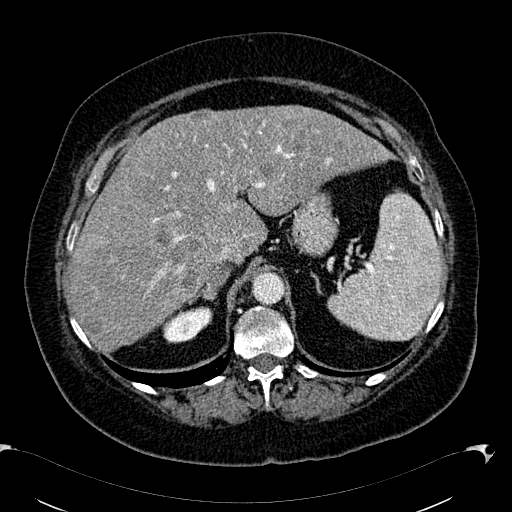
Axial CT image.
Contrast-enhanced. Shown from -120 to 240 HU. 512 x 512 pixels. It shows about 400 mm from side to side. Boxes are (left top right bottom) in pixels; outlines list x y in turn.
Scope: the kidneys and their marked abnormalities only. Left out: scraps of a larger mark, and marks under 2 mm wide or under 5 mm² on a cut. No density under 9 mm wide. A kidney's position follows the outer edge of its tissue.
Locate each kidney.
The right renal parenchyma is at (164 308 212 345), at the level of its upper pole. No left kidney on this image.
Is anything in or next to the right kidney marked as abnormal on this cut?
No. No focal abnormality is recorded in the right kidney on this cut.
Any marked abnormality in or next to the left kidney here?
No.